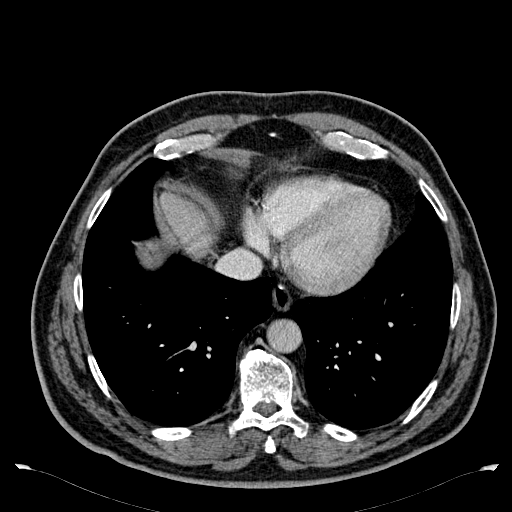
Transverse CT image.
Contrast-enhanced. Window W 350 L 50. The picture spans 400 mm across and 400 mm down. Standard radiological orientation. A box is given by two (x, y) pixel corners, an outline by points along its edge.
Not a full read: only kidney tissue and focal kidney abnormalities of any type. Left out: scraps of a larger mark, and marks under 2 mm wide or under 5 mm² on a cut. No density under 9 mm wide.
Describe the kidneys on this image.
The slice lies above the level of the kidneys, by about 6 cm; no kidney tissue is cut.